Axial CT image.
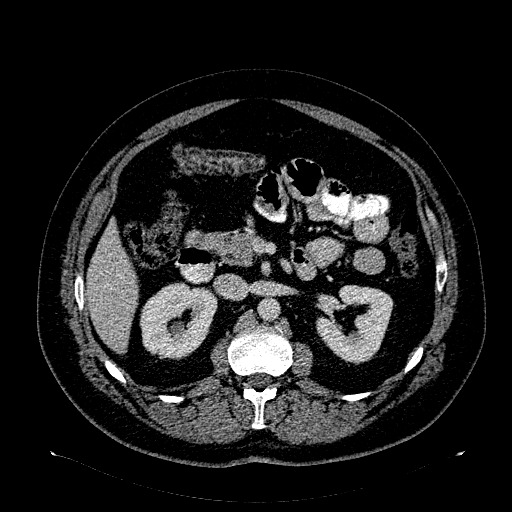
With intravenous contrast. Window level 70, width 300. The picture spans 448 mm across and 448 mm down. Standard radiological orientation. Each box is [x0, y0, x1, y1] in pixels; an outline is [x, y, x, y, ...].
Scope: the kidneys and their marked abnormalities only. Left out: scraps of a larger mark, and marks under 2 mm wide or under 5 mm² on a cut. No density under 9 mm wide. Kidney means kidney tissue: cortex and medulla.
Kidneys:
The right renal parenchyma is at [140, 282, 219, 360]. Left kidney tissue: [315, 283, 394, 364], cut through its middle third.
The right kidney shows no marked lesion here.